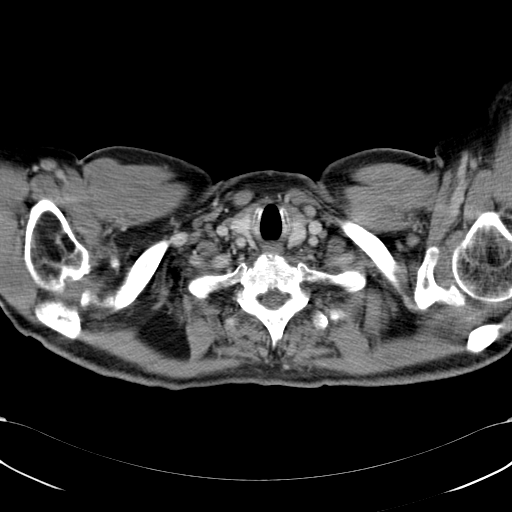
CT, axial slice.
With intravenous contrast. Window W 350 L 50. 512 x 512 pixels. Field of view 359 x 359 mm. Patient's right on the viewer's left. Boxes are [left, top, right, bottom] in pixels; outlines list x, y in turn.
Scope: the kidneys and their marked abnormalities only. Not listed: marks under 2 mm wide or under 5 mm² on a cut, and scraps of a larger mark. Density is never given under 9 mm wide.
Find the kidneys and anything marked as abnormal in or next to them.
No kidney is on this slice, which lies roughly 29 cm above the level of the kidneys.